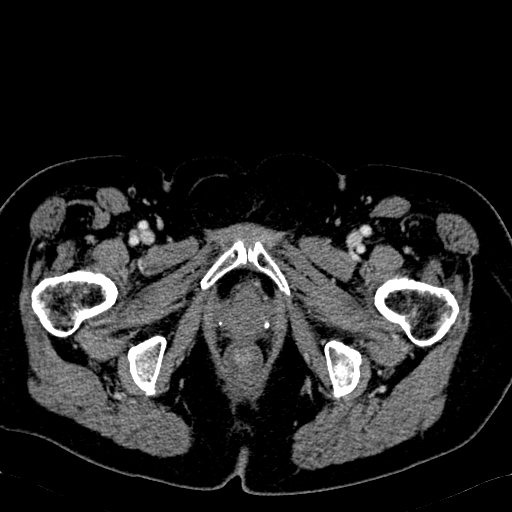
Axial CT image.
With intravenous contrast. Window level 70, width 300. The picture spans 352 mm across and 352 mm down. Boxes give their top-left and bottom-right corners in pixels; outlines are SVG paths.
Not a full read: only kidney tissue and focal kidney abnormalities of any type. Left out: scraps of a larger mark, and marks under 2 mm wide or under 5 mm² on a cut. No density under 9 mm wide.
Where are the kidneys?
No kidney is on this slice, which lies roughly 19 cm below the level of the kidney.
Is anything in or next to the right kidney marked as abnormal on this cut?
No.
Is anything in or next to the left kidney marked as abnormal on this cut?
No.